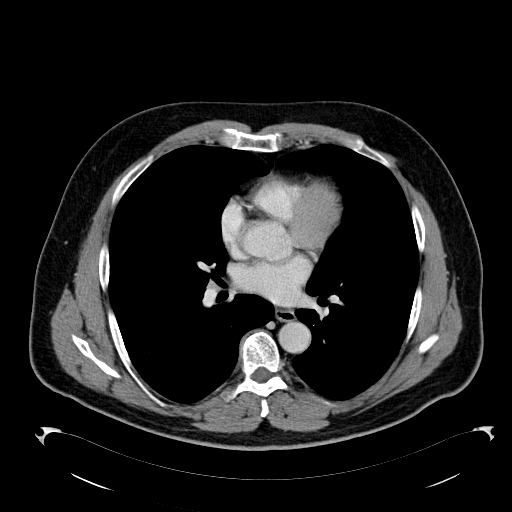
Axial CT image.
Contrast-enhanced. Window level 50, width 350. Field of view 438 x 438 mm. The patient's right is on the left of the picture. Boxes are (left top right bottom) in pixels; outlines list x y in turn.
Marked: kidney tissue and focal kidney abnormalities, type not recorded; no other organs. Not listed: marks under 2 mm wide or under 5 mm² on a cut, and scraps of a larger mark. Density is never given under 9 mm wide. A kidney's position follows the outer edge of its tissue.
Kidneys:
This slice is about 14 cm above the level of the kidneys and shows no kidney.